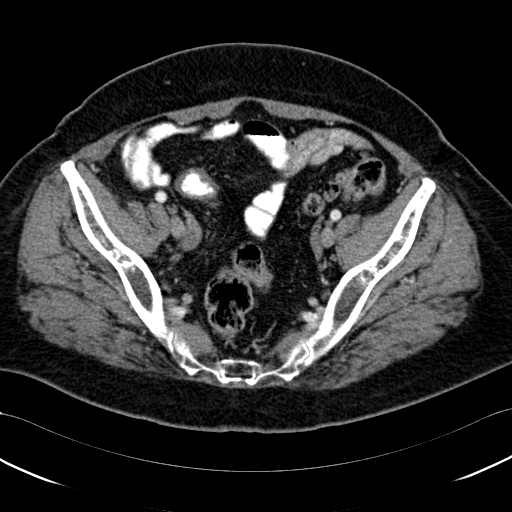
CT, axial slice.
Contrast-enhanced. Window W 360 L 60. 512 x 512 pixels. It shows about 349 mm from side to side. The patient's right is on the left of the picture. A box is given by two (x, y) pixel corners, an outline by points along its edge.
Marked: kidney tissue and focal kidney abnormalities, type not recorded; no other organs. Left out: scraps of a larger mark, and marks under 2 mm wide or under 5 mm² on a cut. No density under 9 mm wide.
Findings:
The slice lies below the level of the kidneys, by roughly 10 cm; no kidney tissue is cut.